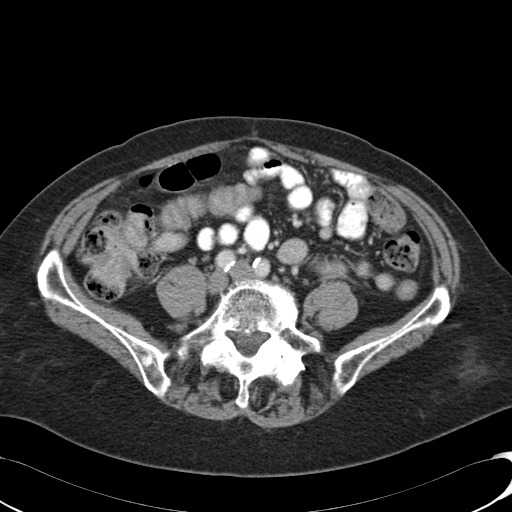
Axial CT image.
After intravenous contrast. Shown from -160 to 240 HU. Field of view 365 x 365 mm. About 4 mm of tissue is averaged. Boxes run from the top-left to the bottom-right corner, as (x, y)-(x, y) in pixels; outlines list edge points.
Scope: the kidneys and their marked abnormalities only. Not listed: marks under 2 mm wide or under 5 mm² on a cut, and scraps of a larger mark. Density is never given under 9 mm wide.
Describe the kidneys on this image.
The slice lies below the level of the kidneys, by less than 3 cm; no kidney tissue is cut.